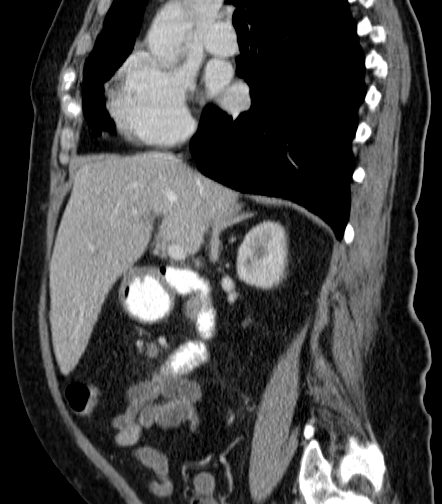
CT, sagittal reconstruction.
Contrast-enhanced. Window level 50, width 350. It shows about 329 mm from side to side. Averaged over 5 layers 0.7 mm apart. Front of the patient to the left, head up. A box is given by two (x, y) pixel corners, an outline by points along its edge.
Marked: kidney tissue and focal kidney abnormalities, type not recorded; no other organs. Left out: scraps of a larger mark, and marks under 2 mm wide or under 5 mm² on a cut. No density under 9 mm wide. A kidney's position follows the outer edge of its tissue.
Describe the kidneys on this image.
The right renal parenchyma is at (235, 220)-(289, 291).